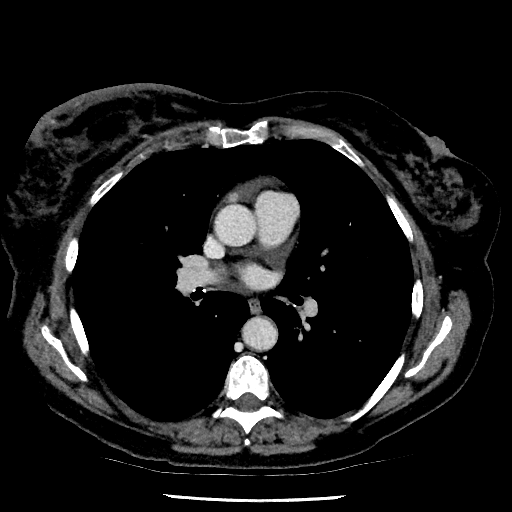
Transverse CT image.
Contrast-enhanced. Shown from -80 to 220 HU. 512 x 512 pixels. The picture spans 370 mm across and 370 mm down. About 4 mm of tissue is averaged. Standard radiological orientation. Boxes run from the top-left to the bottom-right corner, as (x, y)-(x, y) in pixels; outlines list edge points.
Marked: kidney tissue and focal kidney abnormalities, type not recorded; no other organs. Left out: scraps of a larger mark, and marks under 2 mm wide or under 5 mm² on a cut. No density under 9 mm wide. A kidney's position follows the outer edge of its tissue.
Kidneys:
This slice is about 14 cm above the level of the kidneys and shows no kidney.